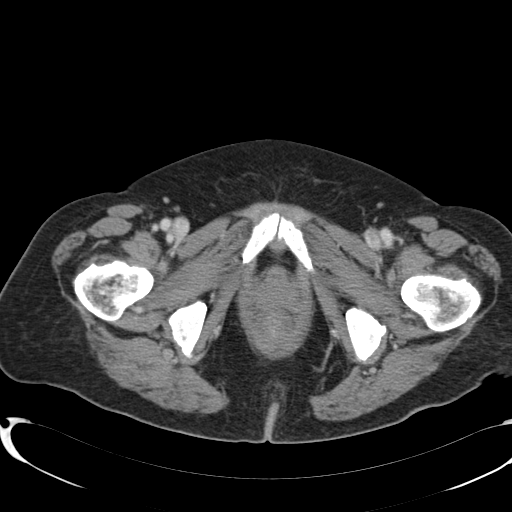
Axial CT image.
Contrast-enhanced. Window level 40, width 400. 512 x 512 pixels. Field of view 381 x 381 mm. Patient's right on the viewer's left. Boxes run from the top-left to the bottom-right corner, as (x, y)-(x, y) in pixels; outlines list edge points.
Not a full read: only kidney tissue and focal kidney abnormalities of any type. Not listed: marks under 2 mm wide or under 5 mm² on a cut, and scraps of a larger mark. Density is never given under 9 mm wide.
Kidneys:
No kidney is on this slice, which lies roughly 18 cm below the level of the kidneys.